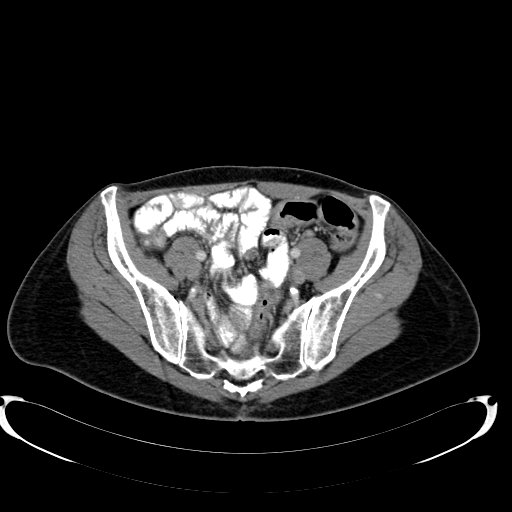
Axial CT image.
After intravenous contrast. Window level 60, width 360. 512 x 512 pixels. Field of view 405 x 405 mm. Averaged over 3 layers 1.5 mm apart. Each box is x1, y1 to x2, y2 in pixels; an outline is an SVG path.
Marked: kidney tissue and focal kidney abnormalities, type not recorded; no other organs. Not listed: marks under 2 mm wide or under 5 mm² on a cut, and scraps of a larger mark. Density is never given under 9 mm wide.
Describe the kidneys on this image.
This slice is roughly 10 cm below the level of the kidney and shows no kidney.